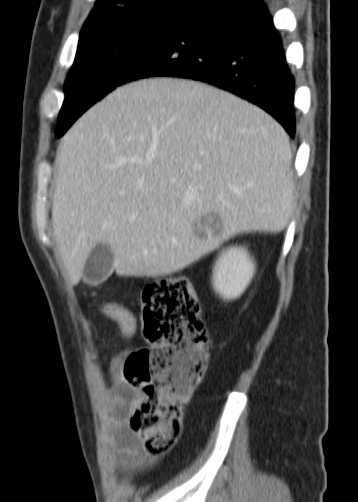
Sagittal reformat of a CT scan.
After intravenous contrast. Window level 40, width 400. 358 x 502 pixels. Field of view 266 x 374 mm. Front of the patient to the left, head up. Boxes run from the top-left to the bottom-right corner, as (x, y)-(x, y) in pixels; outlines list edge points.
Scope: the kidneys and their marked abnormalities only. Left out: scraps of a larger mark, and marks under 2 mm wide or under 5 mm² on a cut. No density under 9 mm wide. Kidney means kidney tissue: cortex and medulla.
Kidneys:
Right kidney (211, 245)-(256, 300).
No focal abnormality is marked in the right kidney on this image.